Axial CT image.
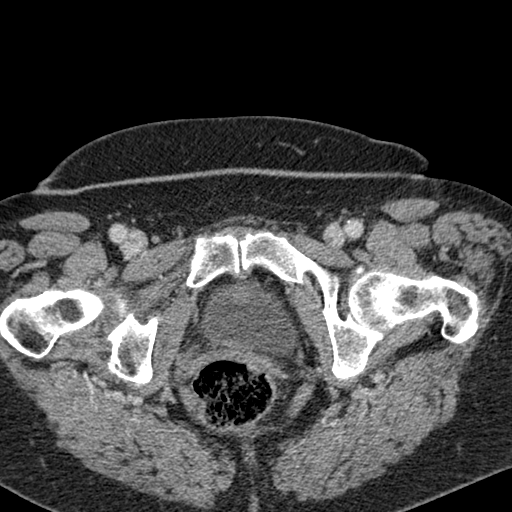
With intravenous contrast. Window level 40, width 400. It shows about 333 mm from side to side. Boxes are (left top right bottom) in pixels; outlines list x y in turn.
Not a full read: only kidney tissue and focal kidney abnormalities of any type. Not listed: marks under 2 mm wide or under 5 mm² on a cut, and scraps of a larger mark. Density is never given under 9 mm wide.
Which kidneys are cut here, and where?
The slice lies below the level of the kidneys, by roughly 18 cm; no kidney tissue is cut.
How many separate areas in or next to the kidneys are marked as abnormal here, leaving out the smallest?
None.